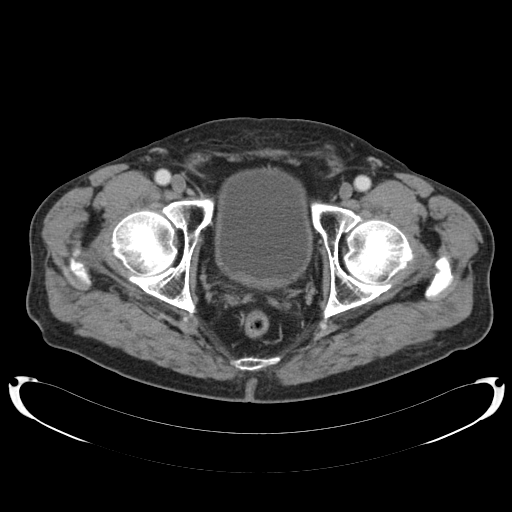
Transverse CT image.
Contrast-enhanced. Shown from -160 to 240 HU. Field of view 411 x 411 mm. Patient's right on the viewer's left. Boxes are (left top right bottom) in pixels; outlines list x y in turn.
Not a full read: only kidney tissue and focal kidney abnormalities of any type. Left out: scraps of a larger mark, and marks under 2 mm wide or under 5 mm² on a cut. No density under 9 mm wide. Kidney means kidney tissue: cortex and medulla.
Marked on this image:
No kidney is on this slice, which lies roughly 15 cm below the level of the kidneys.